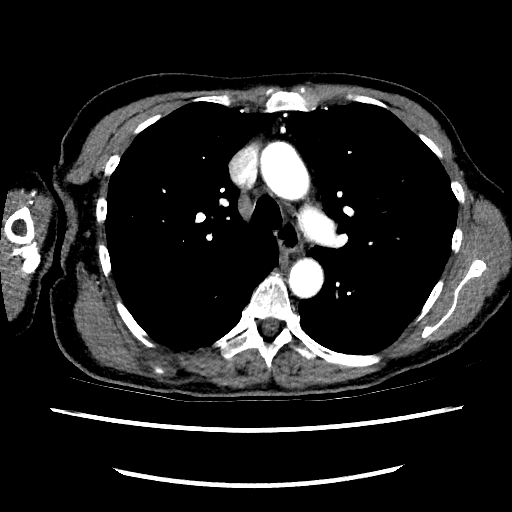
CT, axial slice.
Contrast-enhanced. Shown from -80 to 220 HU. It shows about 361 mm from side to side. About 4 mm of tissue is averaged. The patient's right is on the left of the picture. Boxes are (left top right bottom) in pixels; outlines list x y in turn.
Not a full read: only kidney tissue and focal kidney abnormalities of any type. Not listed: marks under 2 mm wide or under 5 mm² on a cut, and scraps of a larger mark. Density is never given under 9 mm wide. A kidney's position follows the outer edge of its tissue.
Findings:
No kidney is on this slice, which lies roughly 14 cm above the level of the kidneys.